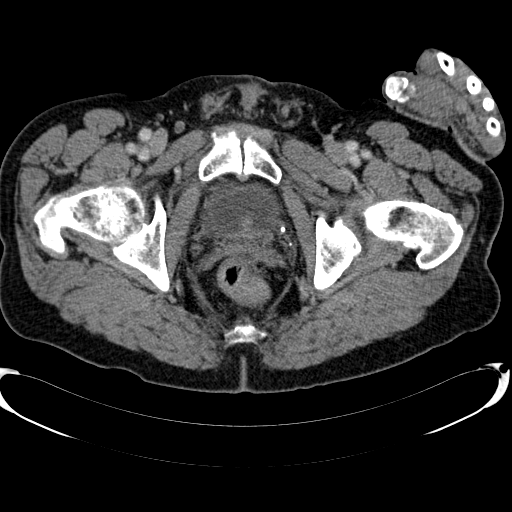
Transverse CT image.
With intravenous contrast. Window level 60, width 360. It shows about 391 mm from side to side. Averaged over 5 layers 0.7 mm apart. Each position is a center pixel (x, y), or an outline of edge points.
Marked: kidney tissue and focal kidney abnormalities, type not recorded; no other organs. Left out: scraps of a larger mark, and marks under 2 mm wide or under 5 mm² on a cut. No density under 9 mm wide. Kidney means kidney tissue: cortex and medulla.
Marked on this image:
No kidney is on this slice, which lies roughly 19 cm below the level of the kidneys.